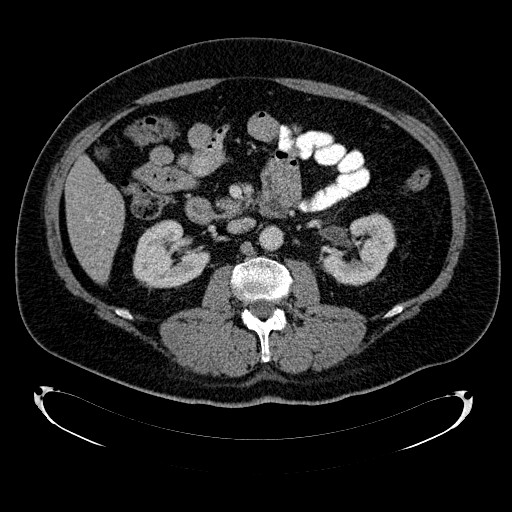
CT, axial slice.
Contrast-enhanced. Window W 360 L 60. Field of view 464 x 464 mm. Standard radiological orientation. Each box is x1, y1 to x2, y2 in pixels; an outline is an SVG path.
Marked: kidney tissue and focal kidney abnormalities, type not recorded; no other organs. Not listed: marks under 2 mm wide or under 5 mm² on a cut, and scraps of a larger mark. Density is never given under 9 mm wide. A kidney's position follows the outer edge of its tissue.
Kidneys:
Right kidney tissue: x1=131 y1=218 x2=212 y2=290; the slice crosses its interpolar region. The left renal parenchyma is at x1=321 y1=212 x2=398 y2=288.
No focal abnormality is marked in either kidney on this image.